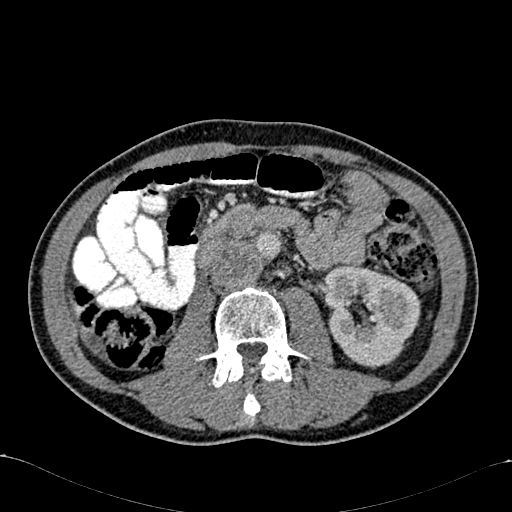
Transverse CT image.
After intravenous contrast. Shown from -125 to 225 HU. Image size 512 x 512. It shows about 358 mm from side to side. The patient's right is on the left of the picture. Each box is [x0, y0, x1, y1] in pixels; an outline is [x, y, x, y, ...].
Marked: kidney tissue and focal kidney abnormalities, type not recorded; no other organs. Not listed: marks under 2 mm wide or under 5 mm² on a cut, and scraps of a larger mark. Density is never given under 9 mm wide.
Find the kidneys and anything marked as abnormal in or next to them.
The right renal fossa holds no kidney. Left kidney [323, 265, 422, 370].
No abnormality is recorded in the left kidney on this cut.